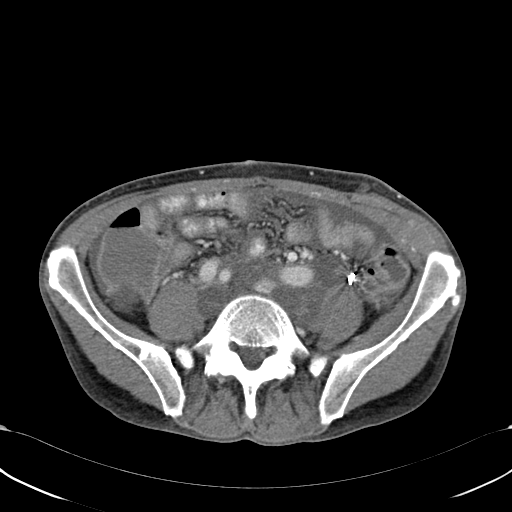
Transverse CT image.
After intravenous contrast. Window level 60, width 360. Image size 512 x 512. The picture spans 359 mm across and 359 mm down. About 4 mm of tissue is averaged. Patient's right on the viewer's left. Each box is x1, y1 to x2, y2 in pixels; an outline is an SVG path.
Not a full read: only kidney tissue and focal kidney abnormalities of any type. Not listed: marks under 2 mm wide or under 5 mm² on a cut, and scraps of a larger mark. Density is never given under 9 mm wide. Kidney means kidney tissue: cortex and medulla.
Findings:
The slice lies below the level of the kidney, by about 3 cm; no kidney tissue is cut.